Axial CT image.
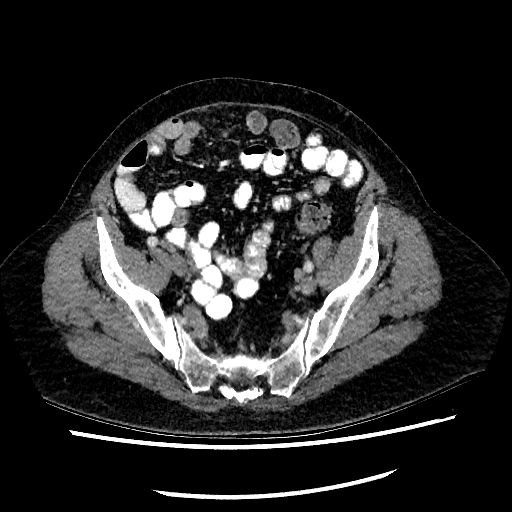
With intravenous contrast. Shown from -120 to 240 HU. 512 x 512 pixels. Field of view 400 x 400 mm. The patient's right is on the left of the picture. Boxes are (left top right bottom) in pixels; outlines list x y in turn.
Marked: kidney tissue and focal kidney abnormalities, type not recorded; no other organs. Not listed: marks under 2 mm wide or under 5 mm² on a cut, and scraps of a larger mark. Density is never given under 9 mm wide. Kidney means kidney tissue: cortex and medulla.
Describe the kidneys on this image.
The slice lies below the level of the kidneys, by roughly 7 cm; no kidney tissue is cut.